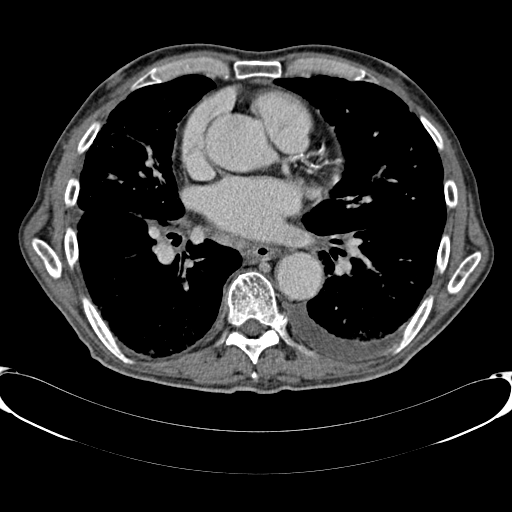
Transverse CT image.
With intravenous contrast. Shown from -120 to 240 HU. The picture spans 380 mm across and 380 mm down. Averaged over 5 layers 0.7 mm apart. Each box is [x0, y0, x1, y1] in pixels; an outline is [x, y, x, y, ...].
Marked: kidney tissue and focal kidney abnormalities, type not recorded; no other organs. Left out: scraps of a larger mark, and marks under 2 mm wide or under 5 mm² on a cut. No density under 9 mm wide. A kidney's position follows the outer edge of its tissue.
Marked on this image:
The slice lies above the level of the kidneys, by about 11 cm; no kidney tissue is cut.